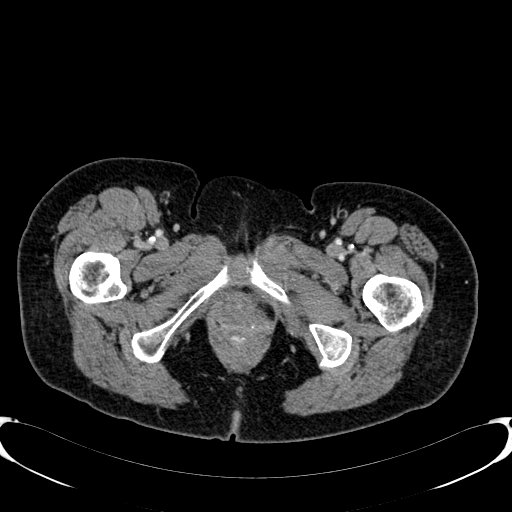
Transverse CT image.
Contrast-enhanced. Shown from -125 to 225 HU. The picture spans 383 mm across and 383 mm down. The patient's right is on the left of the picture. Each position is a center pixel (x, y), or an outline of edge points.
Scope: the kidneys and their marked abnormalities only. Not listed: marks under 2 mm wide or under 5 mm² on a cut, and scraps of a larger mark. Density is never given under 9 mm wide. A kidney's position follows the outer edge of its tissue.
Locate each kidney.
No kidney is on this slice, which lies about 20 cm below the level of the kidneys.
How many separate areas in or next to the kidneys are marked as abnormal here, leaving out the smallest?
None.